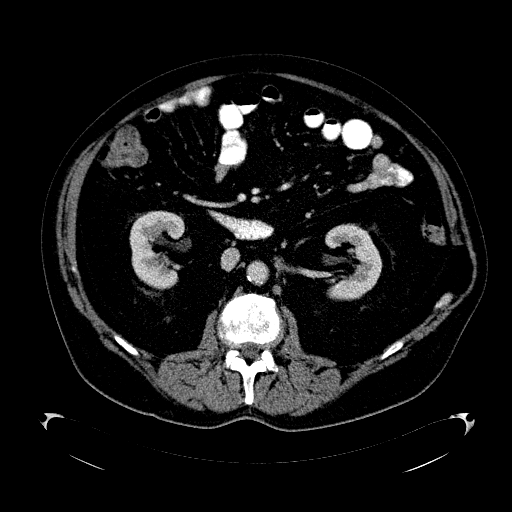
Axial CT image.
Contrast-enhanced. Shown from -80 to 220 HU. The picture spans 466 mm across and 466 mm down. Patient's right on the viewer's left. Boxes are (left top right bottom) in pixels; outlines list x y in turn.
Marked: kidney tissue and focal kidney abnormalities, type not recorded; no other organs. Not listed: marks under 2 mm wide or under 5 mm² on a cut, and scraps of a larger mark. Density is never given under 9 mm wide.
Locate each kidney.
The right renal parenchyma is at (128 209 187 290). Left kidney (323 223 384 302).
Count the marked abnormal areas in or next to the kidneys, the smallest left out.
None.
No lesion is recorded in either kidney on this cut.